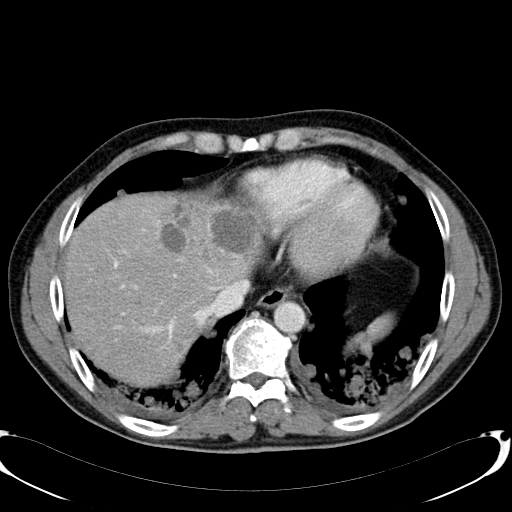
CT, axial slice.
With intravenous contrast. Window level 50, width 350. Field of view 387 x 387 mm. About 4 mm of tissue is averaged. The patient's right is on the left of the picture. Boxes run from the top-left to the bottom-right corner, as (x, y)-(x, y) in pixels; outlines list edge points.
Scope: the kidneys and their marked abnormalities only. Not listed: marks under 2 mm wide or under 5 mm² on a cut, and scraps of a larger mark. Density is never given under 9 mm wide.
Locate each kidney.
The slice lies above the level of the kidney, by roughly 5 cm; no kidney tissue is cut.
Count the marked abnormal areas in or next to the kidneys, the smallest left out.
None.